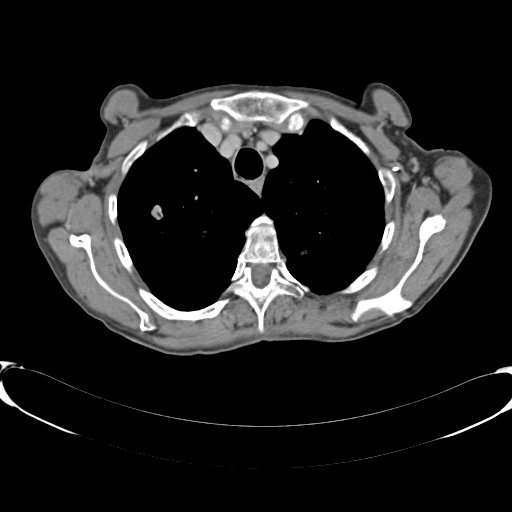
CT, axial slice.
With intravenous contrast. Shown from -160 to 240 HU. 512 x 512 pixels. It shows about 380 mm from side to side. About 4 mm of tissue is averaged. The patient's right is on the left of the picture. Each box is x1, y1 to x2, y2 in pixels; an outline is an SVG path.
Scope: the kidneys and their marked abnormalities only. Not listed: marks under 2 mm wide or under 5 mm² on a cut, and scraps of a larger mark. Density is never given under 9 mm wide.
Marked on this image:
This slice is roughly 19 cm above the level of the kidneys and shows no kidney.